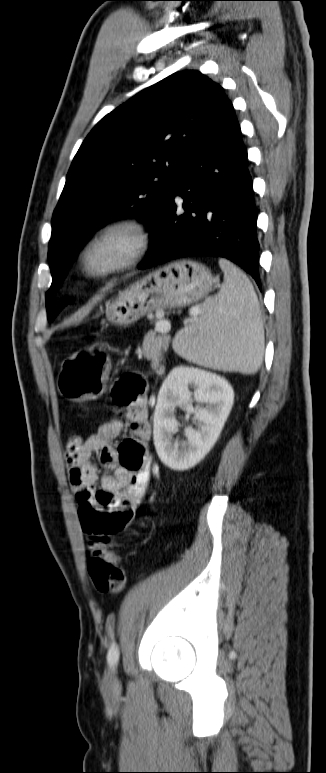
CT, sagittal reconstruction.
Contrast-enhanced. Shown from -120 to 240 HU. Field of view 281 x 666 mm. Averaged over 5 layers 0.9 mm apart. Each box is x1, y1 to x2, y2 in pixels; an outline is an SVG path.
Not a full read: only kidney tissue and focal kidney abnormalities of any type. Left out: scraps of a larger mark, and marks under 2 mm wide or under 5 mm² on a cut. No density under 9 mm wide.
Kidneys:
Left kidney x1=151 y1=364 x2=236 y2=474.
The left kidney shows no marked lesion here.